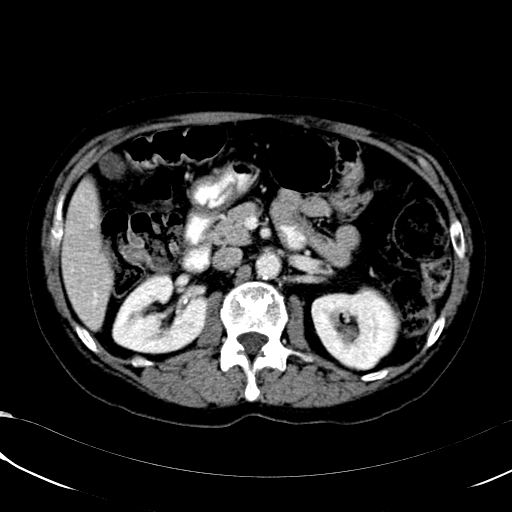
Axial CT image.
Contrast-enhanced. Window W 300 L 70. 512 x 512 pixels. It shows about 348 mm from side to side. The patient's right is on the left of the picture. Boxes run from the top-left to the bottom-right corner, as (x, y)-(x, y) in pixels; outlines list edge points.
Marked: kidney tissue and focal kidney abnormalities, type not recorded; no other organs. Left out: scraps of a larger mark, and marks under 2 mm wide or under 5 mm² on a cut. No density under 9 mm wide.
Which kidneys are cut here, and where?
Right kidney tissue: outline (154, 276) (169, 276) (173, 281) (171, 298) (167, 302) (153, 302) (151, 305) (149, 305) (145, 312) (145, 313) (149, 315) (158, 314) (160, 316) (159, 322) (164, 327) (172, 325) (180, 312) (197, 299) (203, 299) (207, 306) (204, 324) (198, 337) (191, 344) (175, 350) (173, 352) (138, 352) (128, 349) (116, 343) (113, 338) (113, 324) (123, 302) (132, 291) (149, 278), cut through its interpolar region. Left kidney tissue: outline (362, 289) (376, 290) (386, 300) (395, 314) (397, 323) (397, 335) (391, 350) (373, 368) (367, 371) (357, 371) (352, 367) (346, 367) (328, 350) (322, 340) (320, 340) (320, 337) (317, 335) (316, 332) (314, 320) (311, 315) (311, 308) (313, 301) (315, 300) (315, 302) (316, 299) (319, 297) (332, 294) (352, 295); the slice crosses its upper pole.
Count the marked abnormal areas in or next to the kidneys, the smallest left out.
None.
No focal lesion is recorded in either kidney on this cut.